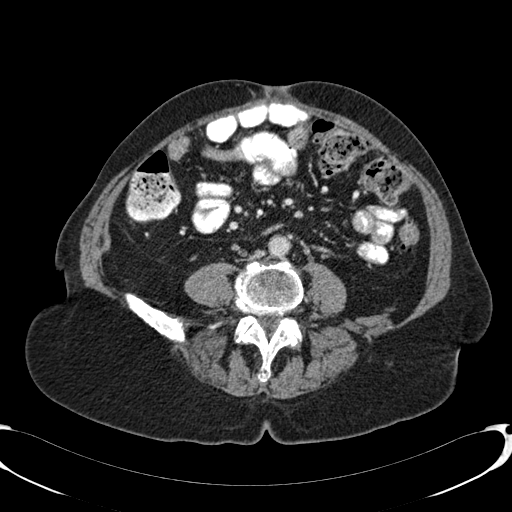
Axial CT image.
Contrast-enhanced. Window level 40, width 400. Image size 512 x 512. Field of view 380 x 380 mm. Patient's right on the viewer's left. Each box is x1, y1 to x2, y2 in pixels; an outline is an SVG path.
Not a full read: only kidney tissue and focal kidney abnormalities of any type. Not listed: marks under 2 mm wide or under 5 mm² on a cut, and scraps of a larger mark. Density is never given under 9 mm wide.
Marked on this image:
This slice is less than 3 cm below the level of the kidneys and shows no kidney.